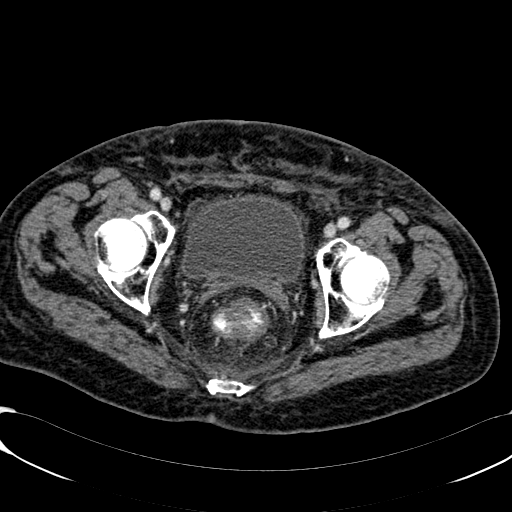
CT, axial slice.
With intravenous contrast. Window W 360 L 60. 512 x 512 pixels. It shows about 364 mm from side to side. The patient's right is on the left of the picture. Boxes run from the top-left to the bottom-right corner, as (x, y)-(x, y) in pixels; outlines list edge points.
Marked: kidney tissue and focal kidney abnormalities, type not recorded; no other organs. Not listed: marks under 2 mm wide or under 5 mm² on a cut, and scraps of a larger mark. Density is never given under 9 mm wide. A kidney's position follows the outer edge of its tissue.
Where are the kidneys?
No kidney is on this slice, which lies about 14 cm below the level of the kidneys.
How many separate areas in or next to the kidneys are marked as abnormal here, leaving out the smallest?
None.